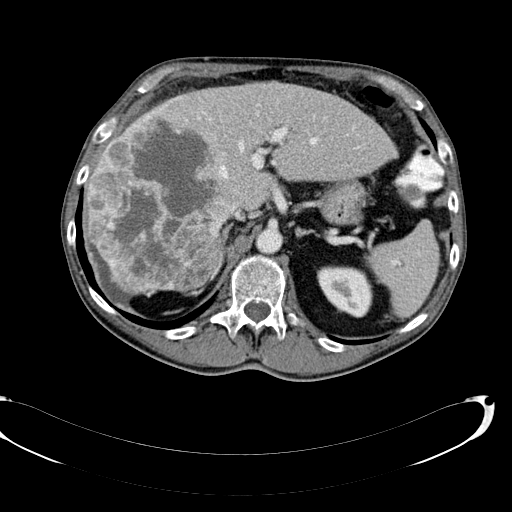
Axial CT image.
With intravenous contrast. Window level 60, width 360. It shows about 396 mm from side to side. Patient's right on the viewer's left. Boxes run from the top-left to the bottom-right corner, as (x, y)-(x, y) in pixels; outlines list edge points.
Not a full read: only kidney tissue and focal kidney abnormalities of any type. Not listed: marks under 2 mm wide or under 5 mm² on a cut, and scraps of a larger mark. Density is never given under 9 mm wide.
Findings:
The right kidney is not seen on this cut. Left kidney tissue: outline (326, 266) (336, 266) (337, 268) (353, 268) (361, 270) (366, 275) (367, 280) (371, 286) (372, 299) (370, 308) (368, 309) (365, 315) (363, 315) (362, 317) (354, 317) (351, 314) (345, 313) (342, 310) (337, 309) (327, 299) (318, 281) (318, 270) (325, 268), cut through its upper third.
The left kidney shows no marked focal lesion here.